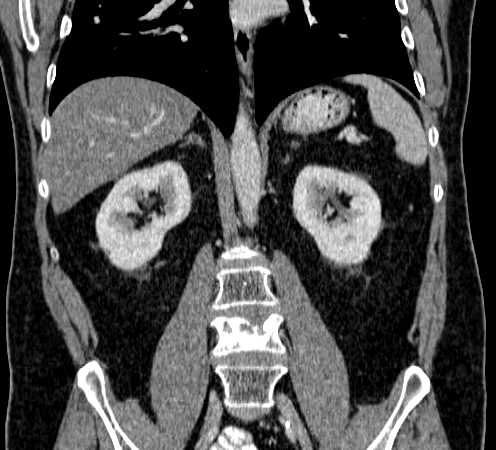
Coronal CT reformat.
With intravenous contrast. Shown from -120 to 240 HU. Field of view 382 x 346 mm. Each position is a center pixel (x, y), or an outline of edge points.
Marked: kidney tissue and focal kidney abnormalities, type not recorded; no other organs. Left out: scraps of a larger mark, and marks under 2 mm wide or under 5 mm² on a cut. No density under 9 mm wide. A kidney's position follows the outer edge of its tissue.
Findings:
Right kidney tissue: outline (168, 160) (173, 160) (180, 164) (188, 176) (191, 185) (192, 195) (192, 203) (189, 216) (186, 220) (184, 220) (180, 224) (178, 224) (168, 231) (160, 250) (153, 259) (144, 265) (141, 265) (130, 271) (119, 269) (109, 261) (107, 256) (111, 254) (111, 251) (105, 250) (101, 247) (97, 231) (95, 228) (96, 218) (101, 205) (109, 194) (113, 185) (122, 177) (131, 172) (142, 170) (144, 168) (149, 168) (159, 162) (166, 162). Left kidney tissue: outline (307, 166) (324, 166) (326, 168) (332, 168) (342, 172) (346, 172) (358, 177) (367, 183) (375, 192) (381, 210) (380, 226) (376, 229) (373, 244) (368, 255) (363, 259) (363, 261) (357, 261) (355, 263) (340, 263) (336, 261) (318, 246) (310, 231) (304, 226) (302, 226) (297, 220) (294, 212) (293, 193) (299, 173).
6 mm abnormality of the right kidney, lateral part, at center (107, 252).
The left kidney shows no marked abnormality here.